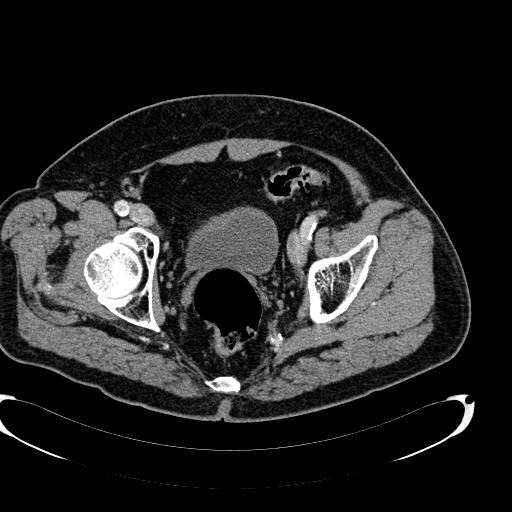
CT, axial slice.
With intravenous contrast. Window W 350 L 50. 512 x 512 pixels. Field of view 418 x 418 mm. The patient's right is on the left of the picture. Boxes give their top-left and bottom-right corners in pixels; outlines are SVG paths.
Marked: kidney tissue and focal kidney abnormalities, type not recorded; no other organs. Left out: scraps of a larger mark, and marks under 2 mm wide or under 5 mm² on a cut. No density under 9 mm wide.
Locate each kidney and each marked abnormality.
The slice lies below the level of the kidneys, by roughly 12 cm; no kidney tissue is cut.